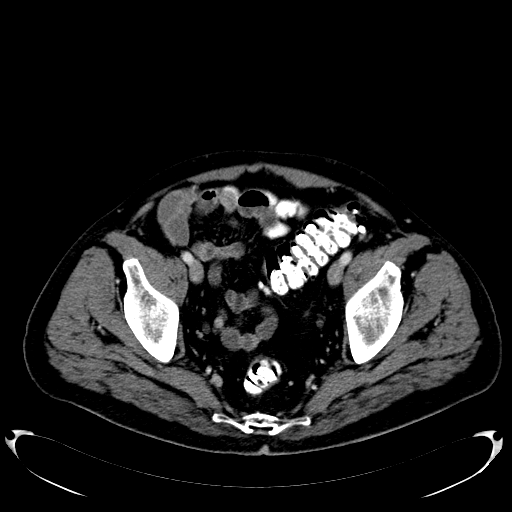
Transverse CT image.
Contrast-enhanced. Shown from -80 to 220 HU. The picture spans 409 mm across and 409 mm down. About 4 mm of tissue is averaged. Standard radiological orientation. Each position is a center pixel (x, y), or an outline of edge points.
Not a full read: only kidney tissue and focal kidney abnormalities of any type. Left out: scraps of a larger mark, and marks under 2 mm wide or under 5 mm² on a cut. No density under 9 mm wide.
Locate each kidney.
No kidney is on this slice, which lies roughly 14 cm below the level of the kidneys.
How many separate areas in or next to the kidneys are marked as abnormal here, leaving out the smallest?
None.